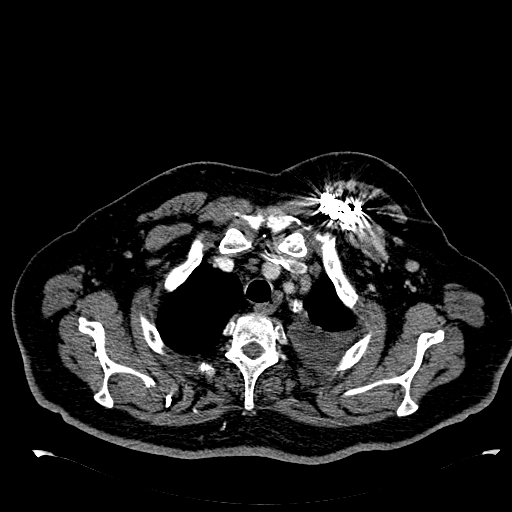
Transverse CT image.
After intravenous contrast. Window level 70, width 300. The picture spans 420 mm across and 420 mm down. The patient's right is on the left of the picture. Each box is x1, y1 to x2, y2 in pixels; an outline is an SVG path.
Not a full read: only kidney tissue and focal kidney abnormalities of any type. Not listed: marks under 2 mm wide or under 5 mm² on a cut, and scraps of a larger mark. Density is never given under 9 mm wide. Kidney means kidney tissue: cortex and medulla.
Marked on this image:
No kidney is on this slice, which lies roughly 24 cm above the level of the kidneys.